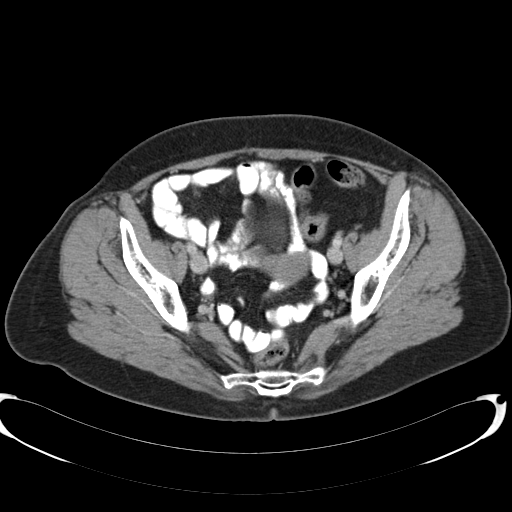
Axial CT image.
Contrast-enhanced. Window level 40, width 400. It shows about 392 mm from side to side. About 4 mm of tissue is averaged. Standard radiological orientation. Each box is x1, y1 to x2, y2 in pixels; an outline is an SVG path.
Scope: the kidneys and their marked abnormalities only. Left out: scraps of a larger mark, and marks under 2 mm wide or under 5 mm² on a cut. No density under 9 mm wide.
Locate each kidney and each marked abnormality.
No kidney is on this slice, which lies about 11 cm below the level of the kidneys.